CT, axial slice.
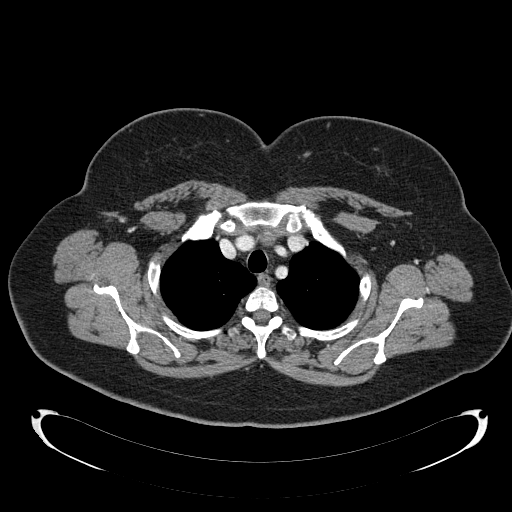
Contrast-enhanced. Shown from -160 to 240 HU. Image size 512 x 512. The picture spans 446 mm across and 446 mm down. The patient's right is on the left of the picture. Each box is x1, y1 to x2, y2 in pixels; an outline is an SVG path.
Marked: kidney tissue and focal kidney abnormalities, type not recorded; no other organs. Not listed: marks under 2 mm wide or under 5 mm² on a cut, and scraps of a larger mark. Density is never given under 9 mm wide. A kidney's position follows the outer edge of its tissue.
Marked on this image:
The slice lies above the level of the kidneys, by about 23 cm; no kidney tissue is cut.